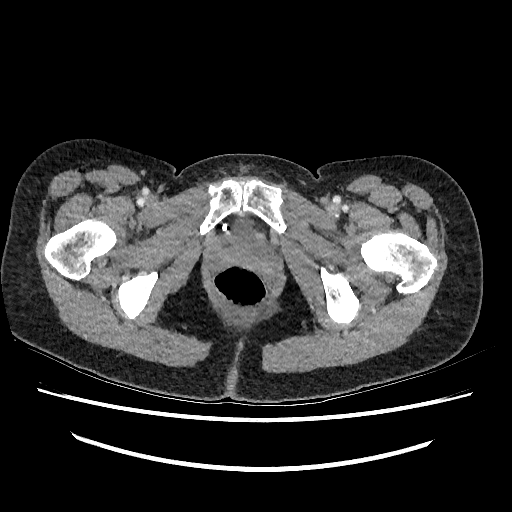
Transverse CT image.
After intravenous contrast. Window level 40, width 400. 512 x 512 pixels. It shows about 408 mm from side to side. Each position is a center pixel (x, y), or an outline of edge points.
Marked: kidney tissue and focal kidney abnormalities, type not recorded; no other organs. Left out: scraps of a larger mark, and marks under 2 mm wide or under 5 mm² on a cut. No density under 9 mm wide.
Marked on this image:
The slice lies below the level of the kidneys, by about 22 cm; no kidney tissue is cut.